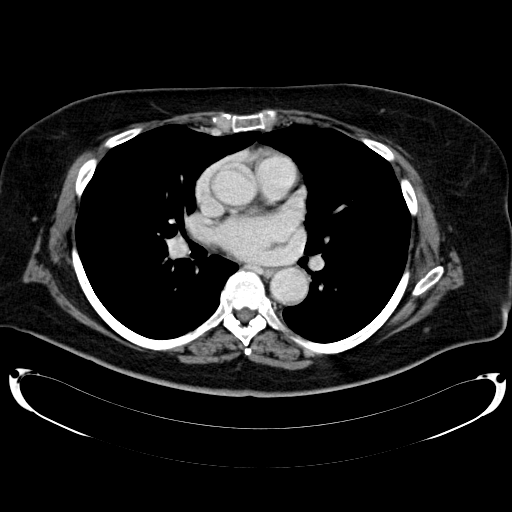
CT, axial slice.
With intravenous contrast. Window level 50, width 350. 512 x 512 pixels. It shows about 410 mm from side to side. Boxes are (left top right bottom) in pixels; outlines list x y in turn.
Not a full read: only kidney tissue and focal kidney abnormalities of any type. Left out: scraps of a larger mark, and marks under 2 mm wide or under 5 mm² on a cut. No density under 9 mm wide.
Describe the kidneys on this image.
This slice is about 18 cm above the level of the kidney and shows no kidney.